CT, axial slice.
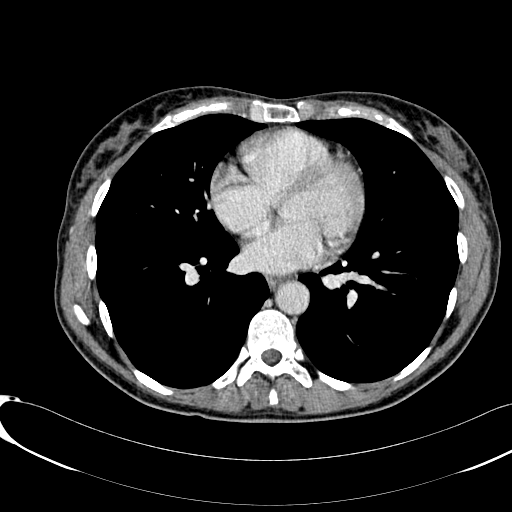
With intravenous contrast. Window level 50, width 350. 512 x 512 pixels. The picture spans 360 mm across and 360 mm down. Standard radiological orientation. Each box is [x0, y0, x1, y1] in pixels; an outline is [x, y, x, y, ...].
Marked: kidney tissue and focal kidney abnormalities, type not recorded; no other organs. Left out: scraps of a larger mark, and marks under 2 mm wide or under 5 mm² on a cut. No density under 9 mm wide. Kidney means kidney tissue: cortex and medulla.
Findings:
The slice lies above the level of the kidneys, by roughly 8 cm; no kidney tissue is cut.